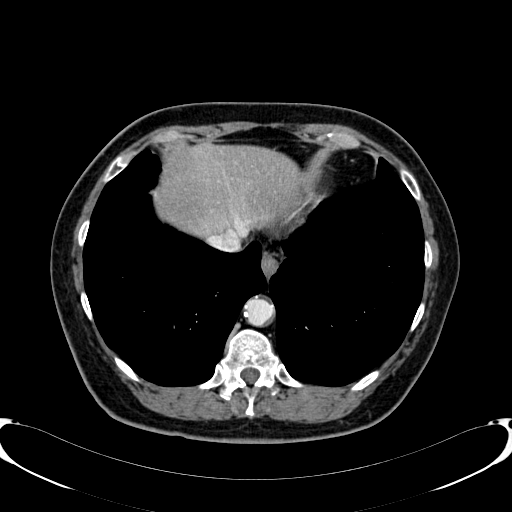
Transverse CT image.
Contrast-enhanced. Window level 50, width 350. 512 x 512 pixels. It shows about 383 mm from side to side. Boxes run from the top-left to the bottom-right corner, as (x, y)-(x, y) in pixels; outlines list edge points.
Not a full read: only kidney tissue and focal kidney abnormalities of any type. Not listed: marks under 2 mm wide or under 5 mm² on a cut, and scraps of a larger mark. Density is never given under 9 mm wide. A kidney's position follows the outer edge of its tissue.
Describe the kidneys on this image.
The slice lies above the level of the kidneys, by about 5 cm; no kidney tissue is cut.